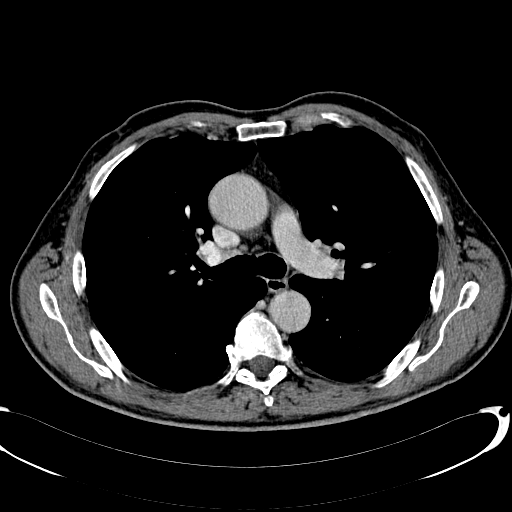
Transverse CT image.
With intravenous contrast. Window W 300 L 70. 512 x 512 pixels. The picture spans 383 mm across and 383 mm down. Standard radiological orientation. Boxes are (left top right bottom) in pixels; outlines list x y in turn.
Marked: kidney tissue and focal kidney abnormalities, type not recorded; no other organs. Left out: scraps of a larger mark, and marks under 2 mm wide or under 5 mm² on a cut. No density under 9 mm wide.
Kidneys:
This slice is about 18 cm above the level of the kidneys and shows no kidney.